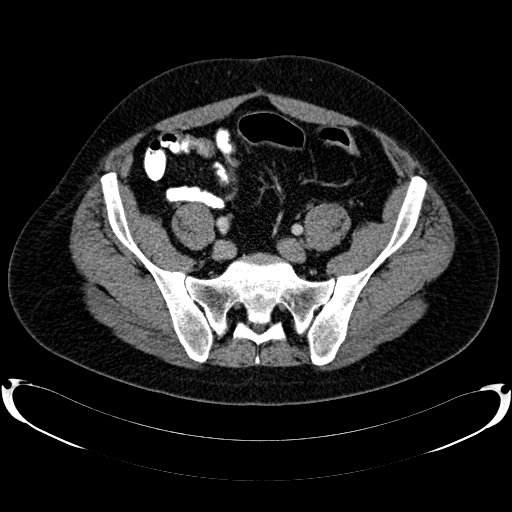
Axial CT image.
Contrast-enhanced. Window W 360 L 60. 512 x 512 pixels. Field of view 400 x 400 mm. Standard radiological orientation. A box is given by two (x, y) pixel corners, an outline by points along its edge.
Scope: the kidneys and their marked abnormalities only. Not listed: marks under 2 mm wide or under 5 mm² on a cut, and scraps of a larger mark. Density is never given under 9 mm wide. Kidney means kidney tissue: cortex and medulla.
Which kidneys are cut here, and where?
The slice lies below the level of the kidneys, by about 10 cm; no kidney tissue is cut.
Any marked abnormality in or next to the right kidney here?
No.
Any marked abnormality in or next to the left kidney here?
No.